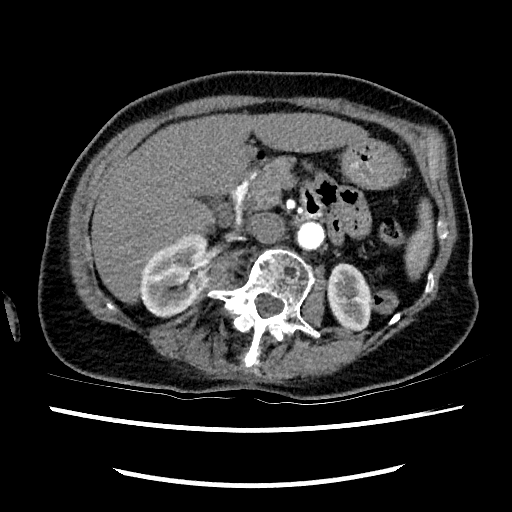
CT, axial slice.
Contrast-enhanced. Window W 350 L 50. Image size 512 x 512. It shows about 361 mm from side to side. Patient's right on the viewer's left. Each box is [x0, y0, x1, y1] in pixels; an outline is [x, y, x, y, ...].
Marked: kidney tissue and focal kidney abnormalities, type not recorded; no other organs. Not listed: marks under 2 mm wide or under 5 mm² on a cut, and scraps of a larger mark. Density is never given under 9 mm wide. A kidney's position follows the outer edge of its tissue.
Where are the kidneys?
The right renal parenchyma is at [139, 234, 211, 318]; the slice crosses its interpolar region. Left kidney tissue: [327, 262, 373, 332], at the level of its lower pole.
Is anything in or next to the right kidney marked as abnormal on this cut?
No. No abnormality is recorded in the right kidney on this cut.
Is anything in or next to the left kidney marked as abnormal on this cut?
No. No focal abnormality is marked in the left kidney on this image.